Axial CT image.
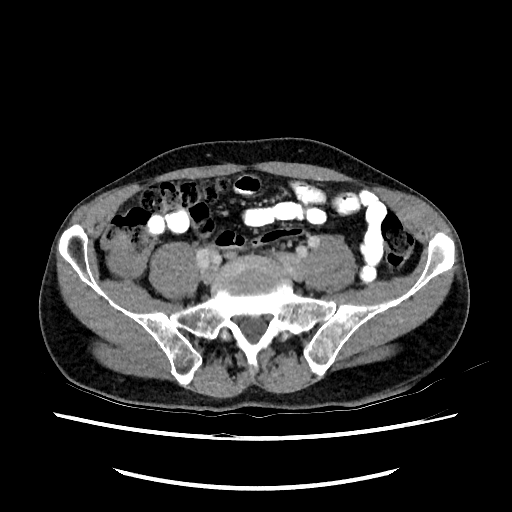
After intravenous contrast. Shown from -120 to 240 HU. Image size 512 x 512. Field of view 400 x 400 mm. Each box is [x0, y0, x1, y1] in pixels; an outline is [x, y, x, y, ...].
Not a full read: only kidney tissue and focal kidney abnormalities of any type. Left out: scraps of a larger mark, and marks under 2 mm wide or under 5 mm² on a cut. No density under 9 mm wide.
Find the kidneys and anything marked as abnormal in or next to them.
No kidney is on this slice, which lies roughly 7 cm below the level of the kidneys.